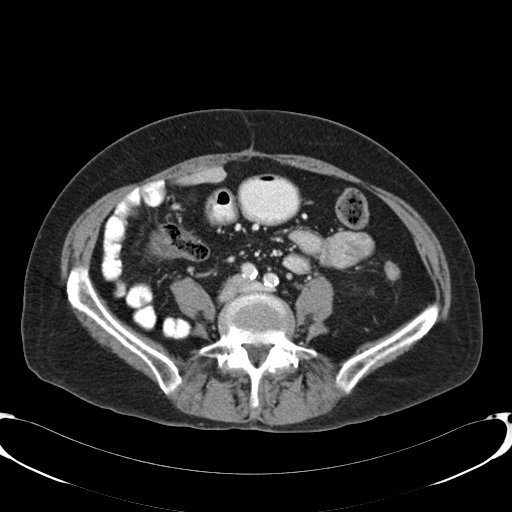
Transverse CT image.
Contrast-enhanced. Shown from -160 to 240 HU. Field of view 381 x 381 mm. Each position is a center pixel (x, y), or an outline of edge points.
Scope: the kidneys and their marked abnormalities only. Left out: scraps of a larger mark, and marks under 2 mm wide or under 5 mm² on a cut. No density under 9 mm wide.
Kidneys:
The slice lies below the level of the kidney, by less than 3 cm; no kidney tissue is cut.